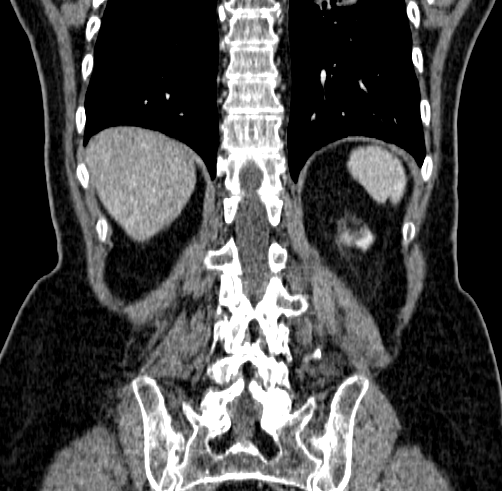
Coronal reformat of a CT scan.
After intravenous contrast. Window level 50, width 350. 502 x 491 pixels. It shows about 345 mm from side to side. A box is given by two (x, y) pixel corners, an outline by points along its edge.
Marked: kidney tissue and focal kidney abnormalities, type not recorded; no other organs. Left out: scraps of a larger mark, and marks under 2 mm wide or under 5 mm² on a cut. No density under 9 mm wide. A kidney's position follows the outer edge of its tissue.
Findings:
The right kidney is not seen on this cut. Left kidney tissue: outline (362, 231) (372, 231) (374, 234) (374, 238) (370, 244) (370, 246) (364, 251) (360, 250) (355, 244) (349, 244) (347, 242) (344, 242) (341, 234) (343, 232) (352, 233) (354, 234) (355, 237) (358, 240) (360, 240) (363, 237) (363, 235) (361, 233).
- 6 by 5 mm lesion of the left kidney, at (353, 232)-(364, 241).